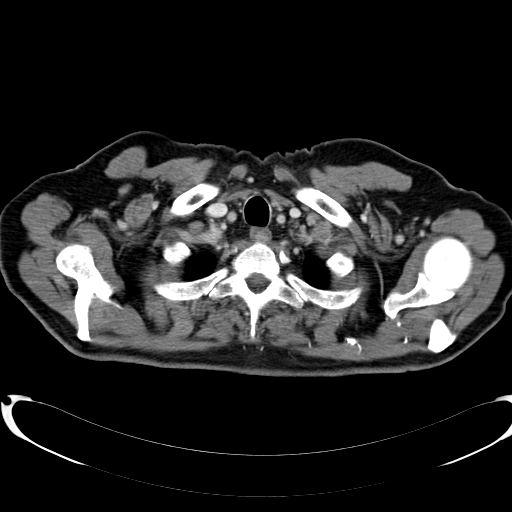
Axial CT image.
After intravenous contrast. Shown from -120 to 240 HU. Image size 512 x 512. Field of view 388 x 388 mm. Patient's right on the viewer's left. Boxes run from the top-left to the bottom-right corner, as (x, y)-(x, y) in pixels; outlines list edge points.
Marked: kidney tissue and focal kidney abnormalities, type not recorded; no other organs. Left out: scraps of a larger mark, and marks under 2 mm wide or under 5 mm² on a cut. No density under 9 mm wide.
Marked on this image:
No kidney is on this slice, which lies roughly 28 cm above the level of the kidneys.